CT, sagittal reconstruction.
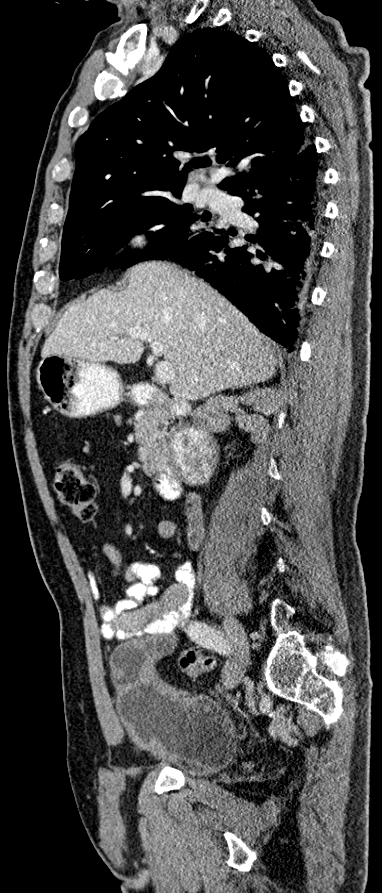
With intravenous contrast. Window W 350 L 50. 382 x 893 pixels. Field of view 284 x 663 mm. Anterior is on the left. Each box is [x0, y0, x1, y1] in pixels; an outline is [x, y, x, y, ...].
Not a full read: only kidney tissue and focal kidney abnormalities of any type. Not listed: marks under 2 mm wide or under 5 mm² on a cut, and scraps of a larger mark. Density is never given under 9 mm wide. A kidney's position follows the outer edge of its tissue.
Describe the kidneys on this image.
Right kidney [168, 422, 218, 487], as outlined; it is close to the midline and possibly not kidney.
No focal abnormality is marked in the right kidney on this image.